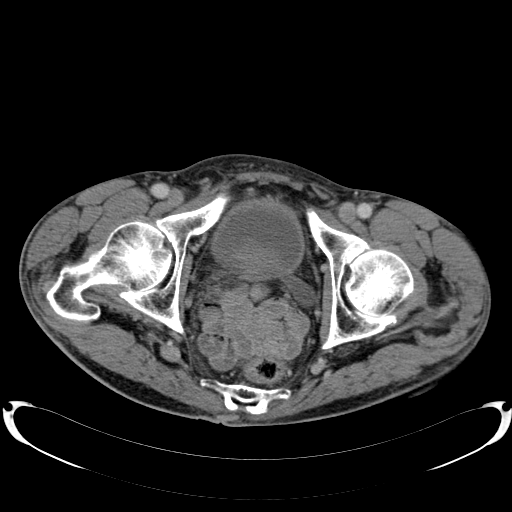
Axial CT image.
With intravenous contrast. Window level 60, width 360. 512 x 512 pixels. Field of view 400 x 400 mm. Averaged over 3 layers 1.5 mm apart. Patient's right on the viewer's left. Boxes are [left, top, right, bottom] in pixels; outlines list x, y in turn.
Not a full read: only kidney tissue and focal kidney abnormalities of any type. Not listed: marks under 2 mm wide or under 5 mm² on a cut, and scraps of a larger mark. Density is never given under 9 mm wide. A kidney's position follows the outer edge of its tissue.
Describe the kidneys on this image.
No kidney is on this slice, which lies about 14 cm below the level of the kidneys.